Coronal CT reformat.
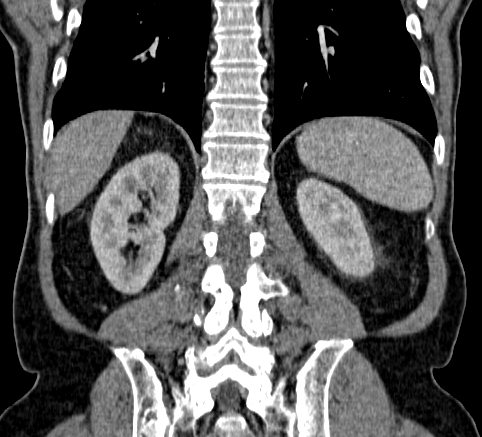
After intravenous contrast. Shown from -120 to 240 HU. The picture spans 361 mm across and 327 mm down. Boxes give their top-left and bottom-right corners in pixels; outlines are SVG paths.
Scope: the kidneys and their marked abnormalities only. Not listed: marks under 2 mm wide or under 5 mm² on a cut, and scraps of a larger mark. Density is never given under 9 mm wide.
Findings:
The right renal parenchyma is at x1=88 y1=148 x2=182 y2=297. The left renal parenchyma is at x1=295 y1=175 x2=375 y2=281.
No focal abnormality is marked in either kidney on this image.